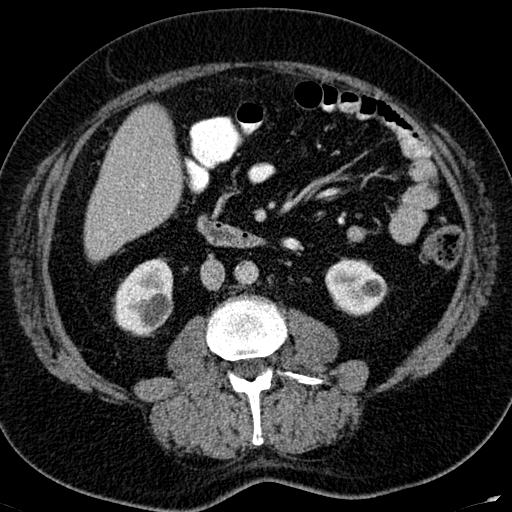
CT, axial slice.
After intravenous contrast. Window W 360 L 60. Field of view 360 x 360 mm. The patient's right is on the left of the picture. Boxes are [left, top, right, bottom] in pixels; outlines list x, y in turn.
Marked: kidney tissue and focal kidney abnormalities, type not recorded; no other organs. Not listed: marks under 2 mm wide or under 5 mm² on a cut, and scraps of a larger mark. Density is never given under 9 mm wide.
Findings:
Right kidney tissue: outline [154, 259, 162, 259, 161, 260, 170, 269, 173, 278, 173, 291, 171, 293, 170, 300, 162, 293, 158, 293, 147, 302, 146, 301, 138, 306, 138, 311, 140, 313, 141, 320, 144, 323, 144, 326, 157, 329, 151, 336, 138, 336, 123, 328, 116, 320, 113, 313, 115, 298, 119, 288, 128, 276, 138, 266, 143, 265, 146, 262], at the level of its lower pole. Left kidney [324, 257, 389, 317], at the level of its lower pole.
The right kidney has a focal abnormality of 27 by 21 mm, posteromedial part, outline [157, 293, 163, 293, 171, 300, 171, 309, 168, 314, 165, 316, 163, 321, 156, 328, 144, 327, 144, 324, 141, 321, 140, 314, 138, 312, 138, 305, 147, 301, 148, 302]; about 20 HU inside, lower than the kidney tissue beside it (about 145 HU). Focal abnormality of the left kidney, lateral part, 15 by 12 mm, at [361, 279, 384, 298]; average density 15 HU, lower than the kidney tissue beside it (about 140 HU).
Impression: two marked focal abnormalities on this image, the largest 27 by 21 mm on the right.